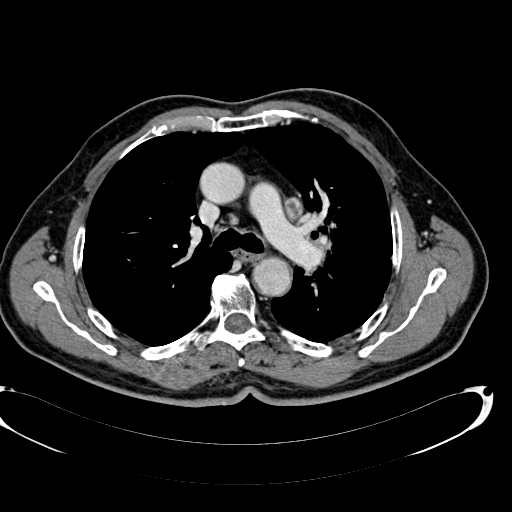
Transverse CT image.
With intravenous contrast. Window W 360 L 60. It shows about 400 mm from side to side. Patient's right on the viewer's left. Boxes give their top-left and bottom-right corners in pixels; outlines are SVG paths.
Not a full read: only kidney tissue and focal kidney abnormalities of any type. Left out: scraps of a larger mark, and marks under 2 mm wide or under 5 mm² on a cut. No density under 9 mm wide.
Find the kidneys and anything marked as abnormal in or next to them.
The slice lies above the level of the kidney, by roughly 19 cm; no kidney tissue is cut.